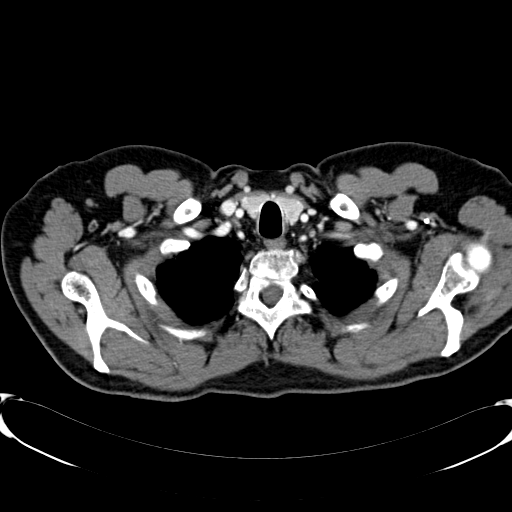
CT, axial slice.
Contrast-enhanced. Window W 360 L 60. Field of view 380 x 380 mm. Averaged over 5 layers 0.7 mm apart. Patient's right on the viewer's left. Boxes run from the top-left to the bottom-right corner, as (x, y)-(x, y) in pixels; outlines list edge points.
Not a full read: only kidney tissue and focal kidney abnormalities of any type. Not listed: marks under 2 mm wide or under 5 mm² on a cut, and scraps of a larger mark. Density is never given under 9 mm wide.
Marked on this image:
The slice lies above the level of the kidneys, by about 29 cm; no kidney tissue is cut.